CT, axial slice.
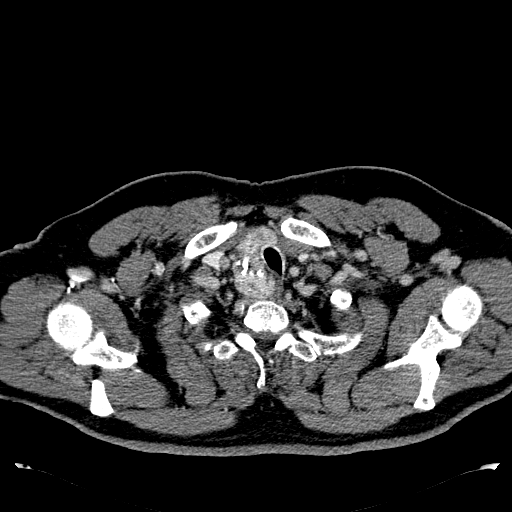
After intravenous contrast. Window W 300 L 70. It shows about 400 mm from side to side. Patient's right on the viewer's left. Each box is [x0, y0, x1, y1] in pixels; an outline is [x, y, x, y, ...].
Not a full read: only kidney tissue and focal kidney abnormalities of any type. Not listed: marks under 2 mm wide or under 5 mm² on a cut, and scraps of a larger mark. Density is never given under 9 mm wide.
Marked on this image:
The slice lies above the level of the kidneys, by about 27 cm; no kidney tissue is cut.